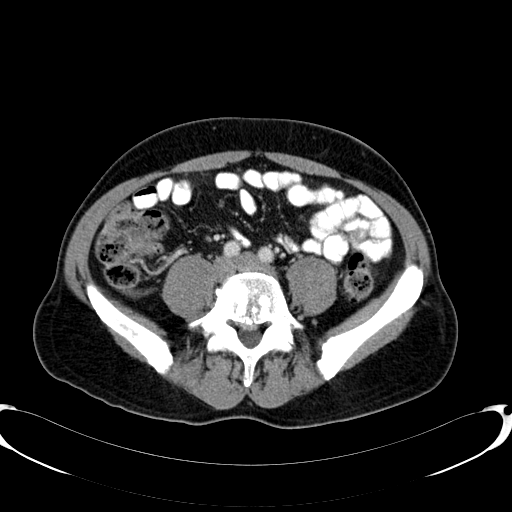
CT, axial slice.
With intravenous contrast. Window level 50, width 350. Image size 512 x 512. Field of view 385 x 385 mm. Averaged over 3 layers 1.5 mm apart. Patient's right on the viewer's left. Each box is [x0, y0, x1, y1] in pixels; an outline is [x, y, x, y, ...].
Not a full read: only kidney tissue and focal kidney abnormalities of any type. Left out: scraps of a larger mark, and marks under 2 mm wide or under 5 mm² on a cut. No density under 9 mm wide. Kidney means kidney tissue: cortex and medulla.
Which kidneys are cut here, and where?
This slice is about 3 cm below the level of the kidneys and shows no kidney.
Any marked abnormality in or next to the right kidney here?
No.
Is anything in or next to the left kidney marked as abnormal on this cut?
No.